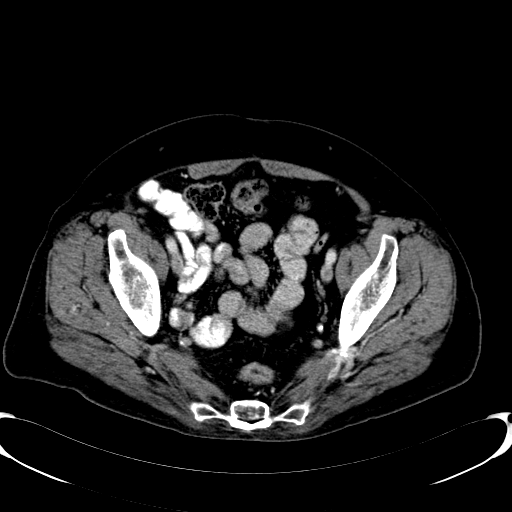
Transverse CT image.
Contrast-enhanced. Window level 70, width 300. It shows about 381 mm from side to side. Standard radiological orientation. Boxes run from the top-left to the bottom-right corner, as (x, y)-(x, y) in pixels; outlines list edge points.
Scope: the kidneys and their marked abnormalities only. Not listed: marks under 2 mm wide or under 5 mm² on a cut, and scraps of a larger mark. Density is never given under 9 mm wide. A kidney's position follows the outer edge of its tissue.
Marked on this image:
No kidney is on this slice, which lies about 9 cm below the level of the kidney.